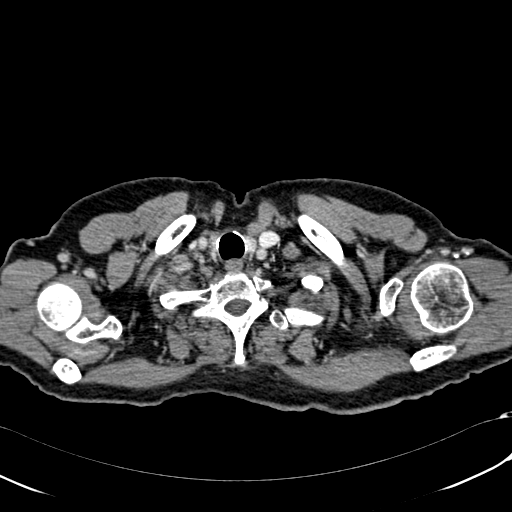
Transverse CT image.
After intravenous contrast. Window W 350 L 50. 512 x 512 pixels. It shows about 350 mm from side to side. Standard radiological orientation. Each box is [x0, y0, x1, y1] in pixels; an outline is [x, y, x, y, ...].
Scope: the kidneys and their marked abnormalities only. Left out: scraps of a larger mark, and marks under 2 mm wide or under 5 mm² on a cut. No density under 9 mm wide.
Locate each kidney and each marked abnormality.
No kidney is on this slice, which lies about 27 cm above the level of the kidneys.